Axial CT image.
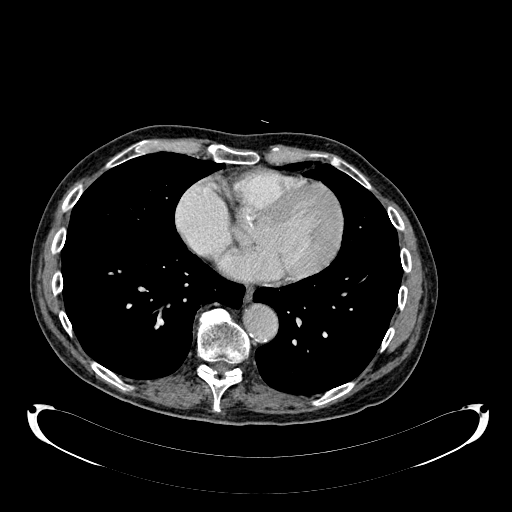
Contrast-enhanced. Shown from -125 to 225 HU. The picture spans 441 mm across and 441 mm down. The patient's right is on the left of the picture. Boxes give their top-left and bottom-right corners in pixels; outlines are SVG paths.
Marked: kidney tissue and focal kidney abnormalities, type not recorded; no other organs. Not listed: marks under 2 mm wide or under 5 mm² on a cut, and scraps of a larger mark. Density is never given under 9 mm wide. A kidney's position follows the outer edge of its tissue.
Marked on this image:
This slice is roughly 7 cm above the level of the kidneys and shows no kidney.